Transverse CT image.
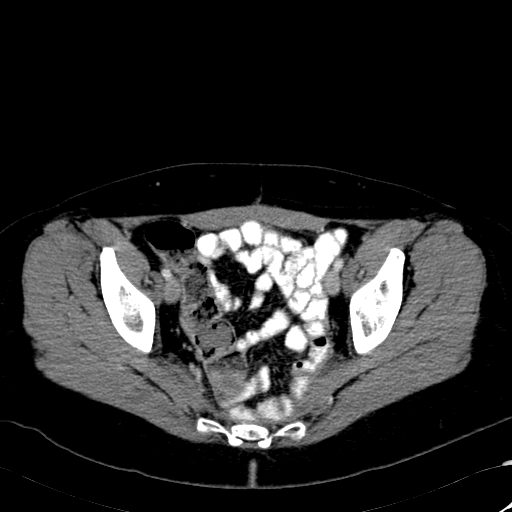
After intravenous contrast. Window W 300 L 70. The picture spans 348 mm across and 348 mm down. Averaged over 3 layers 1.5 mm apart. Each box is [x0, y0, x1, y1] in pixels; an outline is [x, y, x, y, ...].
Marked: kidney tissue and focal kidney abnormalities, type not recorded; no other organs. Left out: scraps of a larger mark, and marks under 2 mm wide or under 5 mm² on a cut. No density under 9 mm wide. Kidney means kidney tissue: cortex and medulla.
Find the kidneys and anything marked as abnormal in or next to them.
The slice lies below the level of the kidneys, by about 10 cm; no kidney tissue is cut.